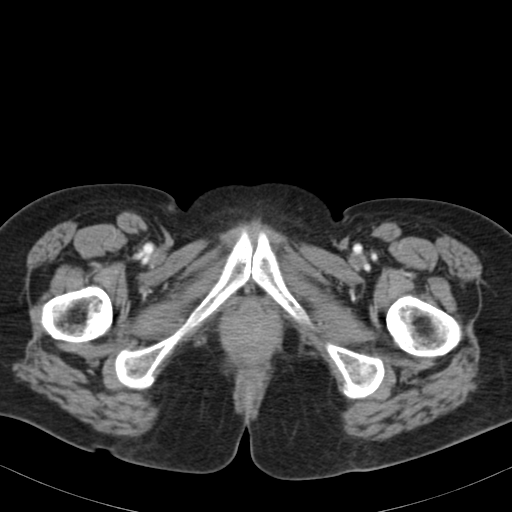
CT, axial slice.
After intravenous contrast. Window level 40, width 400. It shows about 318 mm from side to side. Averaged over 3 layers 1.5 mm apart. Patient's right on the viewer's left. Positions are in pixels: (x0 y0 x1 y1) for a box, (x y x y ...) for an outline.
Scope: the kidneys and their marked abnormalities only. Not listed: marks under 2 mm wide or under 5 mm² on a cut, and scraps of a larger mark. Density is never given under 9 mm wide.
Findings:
This slice is roughly 23 cm below the level of the kidneys and shows no kidney.